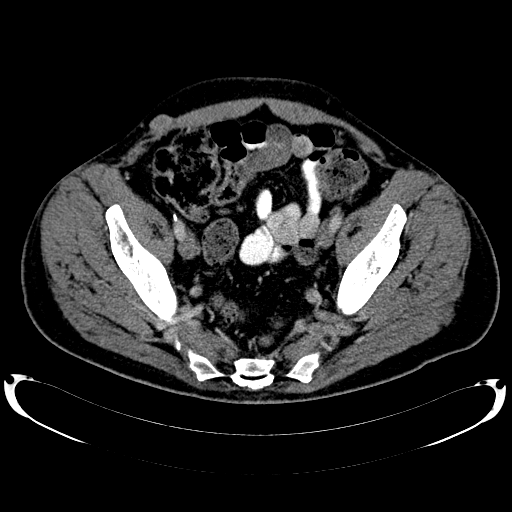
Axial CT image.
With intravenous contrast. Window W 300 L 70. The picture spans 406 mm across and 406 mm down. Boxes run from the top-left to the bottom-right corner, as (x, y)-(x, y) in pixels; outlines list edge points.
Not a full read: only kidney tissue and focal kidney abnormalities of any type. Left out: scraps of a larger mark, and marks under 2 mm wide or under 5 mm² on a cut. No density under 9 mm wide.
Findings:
The slice lies below the level of the kidneys, by about 12 cm; no kidney tissue is cut.